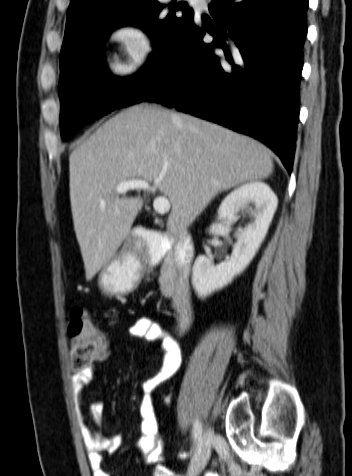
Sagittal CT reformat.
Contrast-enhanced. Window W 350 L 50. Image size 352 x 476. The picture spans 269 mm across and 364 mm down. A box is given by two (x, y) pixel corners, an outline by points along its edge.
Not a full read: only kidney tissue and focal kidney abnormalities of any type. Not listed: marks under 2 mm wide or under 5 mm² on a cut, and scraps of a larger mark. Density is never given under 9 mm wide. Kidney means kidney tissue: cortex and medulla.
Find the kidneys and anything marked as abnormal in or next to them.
Right kidney (190, 180)-(280, 299).
The right kidney shows no marked focal lesion here.